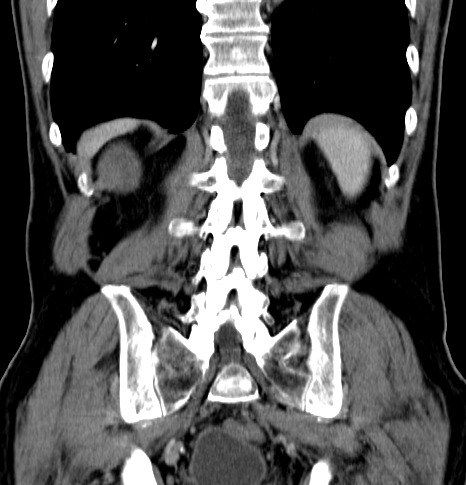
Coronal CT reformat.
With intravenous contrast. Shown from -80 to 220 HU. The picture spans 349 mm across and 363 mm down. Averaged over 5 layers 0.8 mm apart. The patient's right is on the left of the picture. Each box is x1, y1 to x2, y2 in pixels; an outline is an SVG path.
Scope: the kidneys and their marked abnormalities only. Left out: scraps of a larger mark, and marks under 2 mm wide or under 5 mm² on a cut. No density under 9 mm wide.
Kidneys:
Right kidney x1=96 y1=176 x2=133 y2=195. The left kidney is not seen on this cut.
- The right kidney has an abnormality of 35 x 29 mm, at x1=97 y1=143 x2=141 y2=190; about 40 HU inside.